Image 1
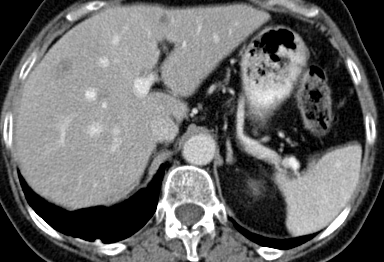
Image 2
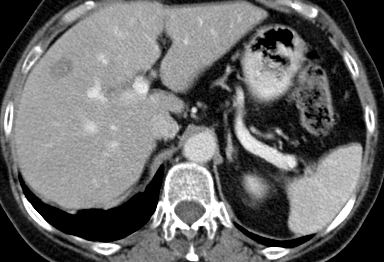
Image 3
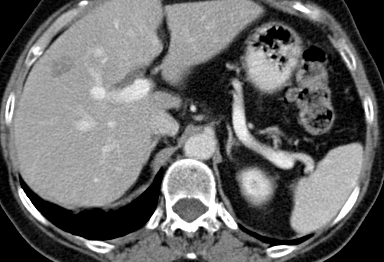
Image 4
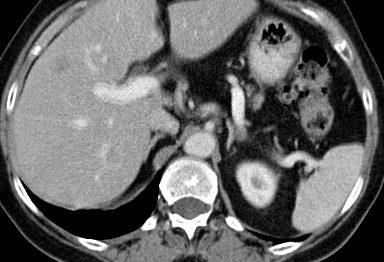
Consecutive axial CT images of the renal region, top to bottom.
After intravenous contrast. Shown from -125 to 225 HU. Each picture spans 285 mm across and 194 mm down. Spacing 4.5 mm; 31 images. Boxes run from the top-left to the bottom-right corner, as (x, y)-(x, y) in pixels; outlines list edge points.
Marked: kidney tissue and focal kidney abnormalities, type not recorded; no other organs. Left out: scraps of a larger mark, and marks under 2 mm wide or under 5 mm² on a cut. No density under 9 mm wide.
Left kidney: first seen on image 2. Image 4: left kidney (234, 160)-(280, 209). Images 1 to 4: no focal abnormality recorded.
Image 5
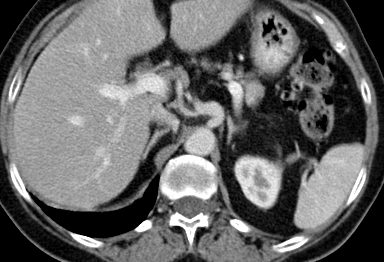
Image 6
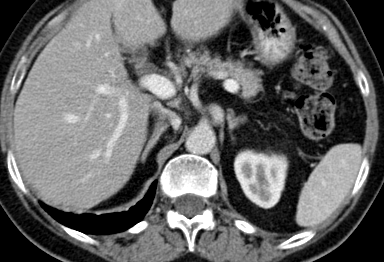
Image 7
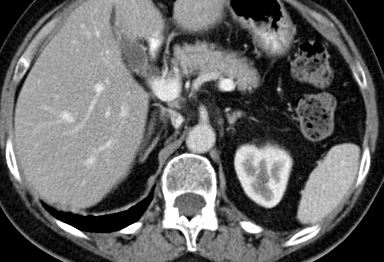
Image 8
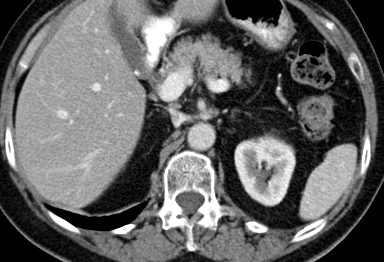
Image 8: left kidney (232, 133)-(297, 208). Images 5 to 8: no focal abnormality recorded.
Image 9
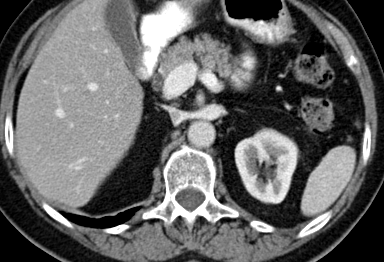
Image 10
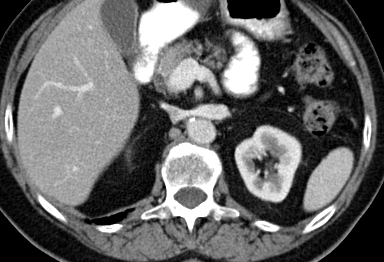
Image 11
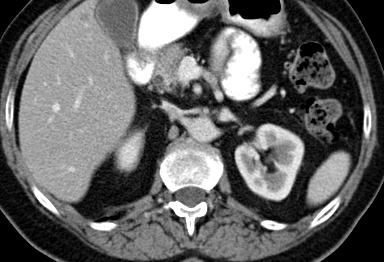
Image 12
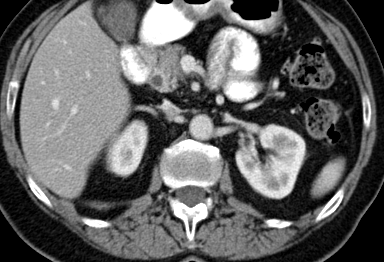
Right kidney: first seen on image 10. On image 9, left kidney (233, 127)-(300, 206). No focal abnormality is marked on images 9 to 12.
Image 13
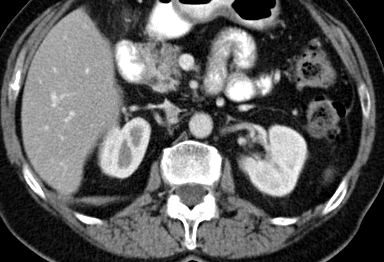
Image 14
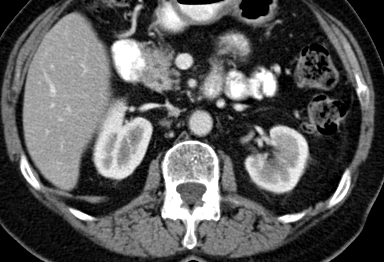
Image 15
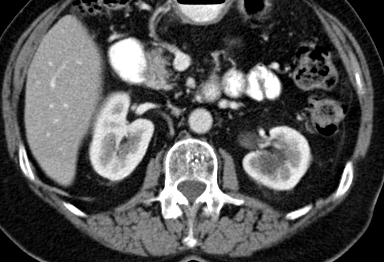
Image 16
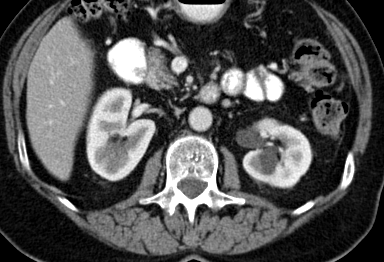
On image 13, right kidney (95, 116)-(153, 180) and left kidney (238, 123)-(309, 199). The right kidney shows a focal abnormality that goes on past image 16. The left kidney shows a focal abnormality that goes on past image 16.
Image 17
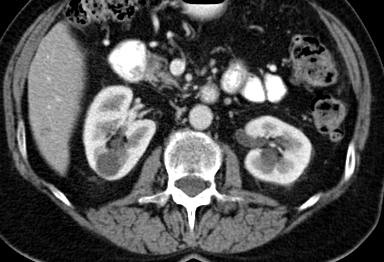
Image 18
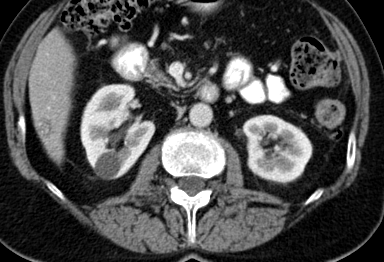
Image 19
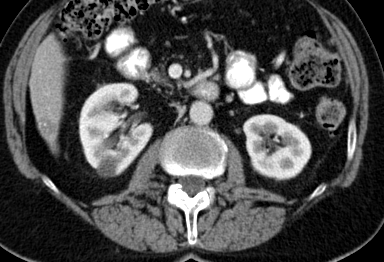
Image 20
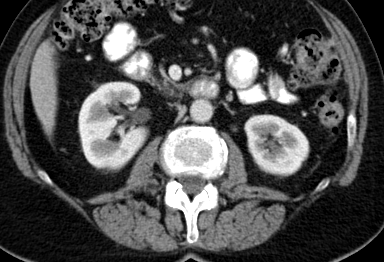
On image 19, right kidney outline (112, 84) (134, 85) (135, 87) (133, 88) (137, 93) (137, 98) (134, 102) (130, 104) (119, 104) (115, 107) (114, 110) (118, 117) (114, 128) (107, 135) (108, 142) (111, 145) (118, 145) (120, 143) (122, 136) (124, 136) (133, 127) (137, 125) (151, 126) (151, 136) (146, 146) (119, 175) (116, 173) (118, 166) (118, 160) (115, 156) (107, 155) (99, 163) (98, 171) (92, 163) (90, 165) (90, 162) (88, 162) (86, 159) (84, 151) (85, 149) (80, 139) (79, 133) (79, 117) (86, 100) (95, 91) (99, 90) (104, 86) and left kidney (242, 112)-(314, 181). The left kidney has a focal abnormality of 21 mm, posteromedial middle third, on images 14 to 17, widest on image 16 at (258, 147)-(280, 177); attenuation near 5 HU, near water density. The right kidney has a focal abnormality of 22 mm, posterior part, at the junction of the middle third and upper third, seen from image 16 to 19; on image 18 it is at (94, 150)-(122, 180); attenuation near 15 HU, close to water in density.
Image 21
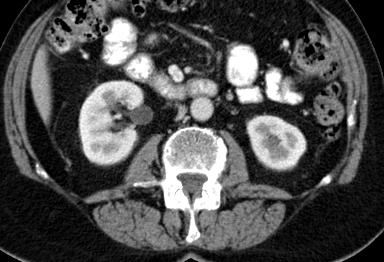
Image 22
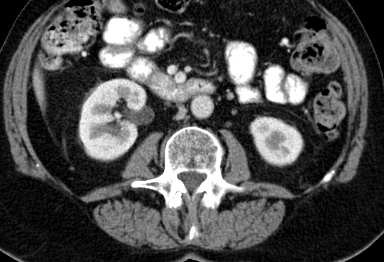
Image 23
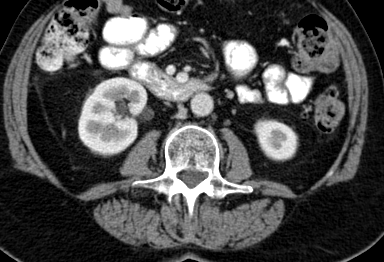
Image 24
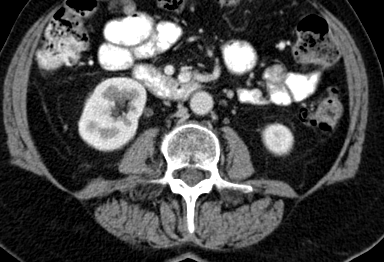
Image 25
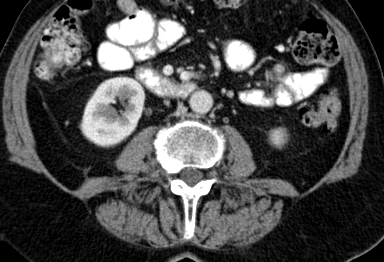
Image 24: right kidney (76, 75)-(148, 153) and left kidney (261, 122)-(295, 157). No focal abnormality is marked on images 21 to 25. Left kidney: last seen on image 25.
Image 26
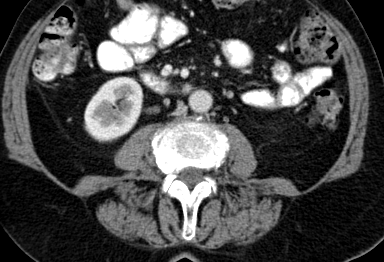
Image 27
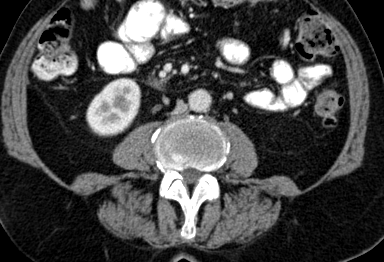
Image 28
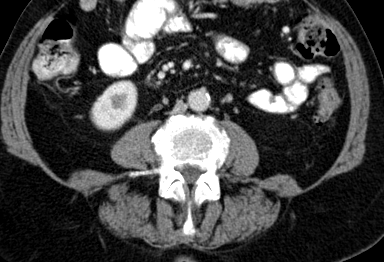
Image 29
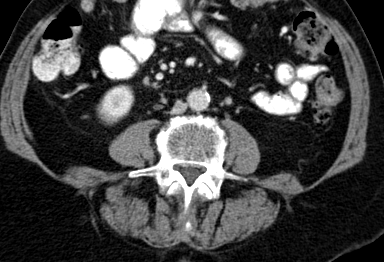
Image 27: right kidney (84, 77)-(142, 137). Images 26 to 29: no focal abnormality recorded.
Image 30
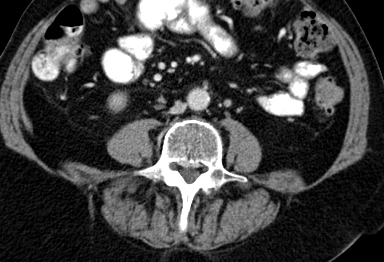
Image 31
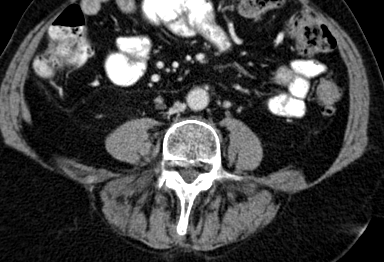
No focal abnormality is marked on images 30 to 31. The right kidney ends on image 30.
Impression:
The right kidney measures about 10.5 cm from pole to pole (tissue volume about 130 mL), with one marked focal abnormality.
The left kidney measures about 12 cm from pole to pole (tissue volume about 140 mL), with one marked focal abnormality seen on these images.